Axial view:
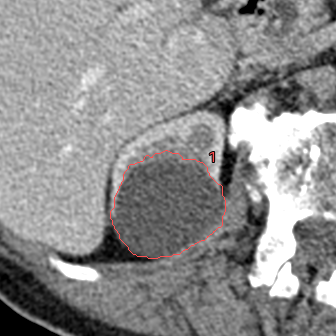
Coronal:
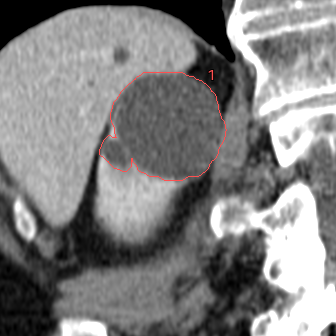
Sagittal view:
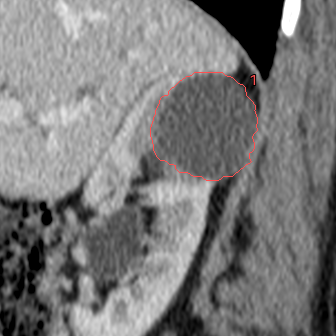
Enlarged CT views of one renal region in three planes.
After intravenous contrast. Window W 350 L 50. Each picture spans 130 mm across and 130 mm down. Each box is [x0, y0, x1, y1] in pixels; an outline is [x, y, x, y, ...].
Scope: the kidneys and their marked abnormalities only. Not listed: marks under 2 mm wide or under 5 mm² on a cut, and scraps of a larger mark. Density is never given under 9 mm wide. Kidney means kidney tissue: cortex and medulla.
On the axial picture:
Right kidney tissue: outline [190, 114, 210, 114, 217, 117, 221, 121, 224, 129, 224, 145, 221, 150, 219, 184, 216, 184, 208, 176, 206, 168, 202, 164, 195, 161, 182, 161, 178, 155, 172, 155, 166, 152, 161, 155, 156, 155, 154, 159, 147, 157, 143, 163, 131, 166, 125, 175, 125, 181, 116, 199, 112, 199, 112, 189, 114, 187, 112, 182, 114, 180, 116, 164, 121, 151, 137, 135, 152, 128, 160, 121, 164, 121, 166, 119, 175, 119, 177, 117, 185, 117], at the level of its upper third.
1. 44 x 39 mm focal lesion of the right kidney, posterior part, about 5 HU inside, close to water in density, lower than the kidney tissue beside it (about 105 HU).
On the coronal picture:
Right kidney tissue: outline [103, 158, 108, 159, 115, 167, 123, 170, 125, 170, 130, 165, 130, 159, 134, 159, 138, 164, 139, 169, 150, 175, 160, 175, 165, 179, 182, 179, 188, 175, 196, 175, 196, 179, 184, 184, 175, 193, 162, 210, 150, 232, 139, 240, 129, 241, 123, 237, 117, 236, 107, 228, 104, 224, 103, 216, 99, 212, 99, 196, 101, 192, 100, 167, 101, 160].
1. The right kidney has a focal lesion of 49 x 44 mm, medial upper third.
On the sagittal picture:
Right kidney tissue: outline [177, 74, 188, 74, 188, 78, 177, 86, 168, 97, 162, 100, 157, 112, 152, 132, 155, 141, 155, 149, 161, 159, 166, 159, 171, 163, 175, 163, 178, 169, 181, 171, 189, 171, 192, 174, 203, 175, 210, 179, 219, 179, 219, 183, 211, 192, 211, 196, 208, 201, 206, 208, 206, 221, 204, 224, 204, 234, 195, 255, 195, 259, 191, 263, 186, 274, 181, 291, 174, 298, 165, 314, 159, 317, 152, 329, 144, 335, 75, 335, 71, 330, 71, 319, 73, 311, 77, 305, 82, 306, 84, 301, 91, 300, 96, 307, 101, 307, 112, 292, 122, 287, 126, 287, 129, 284, 138, 282, 141, 262, 146, 258, 151, 250, 152, 242, 156, 234, 156, 210, 151, 203, 151, 198, 162, 175, 162, 172, 152, 160, 144, 160, 140, 165, 138, 174, 134, 178, 128, 180, 123, 187, 118, 191, 108, 195, 102, 201, 96, 202, 93, 205, 87, 205, 86, 194, 90, 173, 138, 97, 153, 82, 160, 81, 164, 78, 174, 77].
1. 42 x 41 mm focal lesion of the right kidney, posterior upper third.
Axial [110, 150, 226, 259], coronal [99, 72, 227, 181] and sagittal [150, 72, 258, 181] show the same focal lesion: right kidney, posterior upper third, 48 x 41 x 41 mm (transverse x AP x craniocaudal).